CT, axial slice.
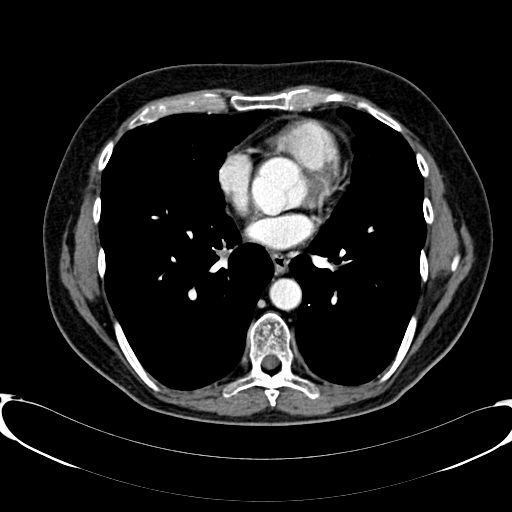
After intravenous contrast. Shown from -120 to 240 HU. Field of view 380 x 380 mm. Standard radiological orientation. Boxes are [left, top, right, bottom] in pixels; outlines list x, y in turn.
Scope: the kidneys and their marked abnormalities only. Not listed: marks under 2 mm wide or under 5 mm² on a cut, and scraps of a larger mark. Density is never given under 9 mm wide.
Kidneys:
The slice lies above the level of the kidneys, by about 14 cm; no kidney tissue is cut.